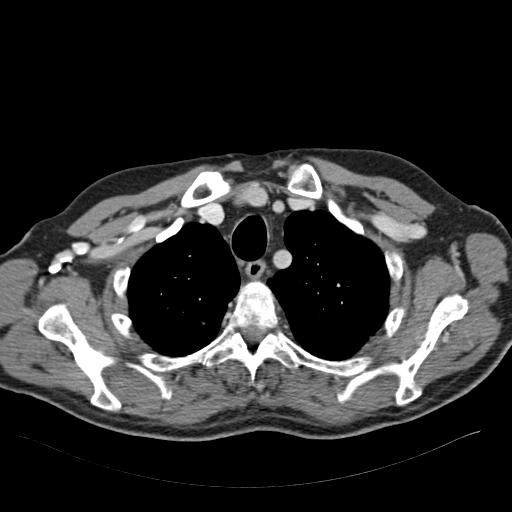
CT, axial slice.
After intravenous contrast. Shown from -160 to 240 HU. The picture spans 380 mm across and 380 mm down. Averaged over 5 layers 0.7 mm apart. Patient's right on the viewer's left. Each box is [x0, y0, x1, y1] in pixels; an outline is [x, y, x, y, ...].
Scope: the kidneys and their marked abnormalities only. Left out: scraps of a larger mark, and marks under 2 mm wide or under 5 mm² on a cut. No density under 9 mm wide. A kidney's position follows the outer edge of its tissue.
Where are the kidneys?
The slice lies above the level of the kidneys, by roughly 23 cm; no kidney tissue is cut.
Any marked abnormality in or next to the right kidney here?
No.
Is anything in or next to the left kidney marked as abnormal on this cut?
No.